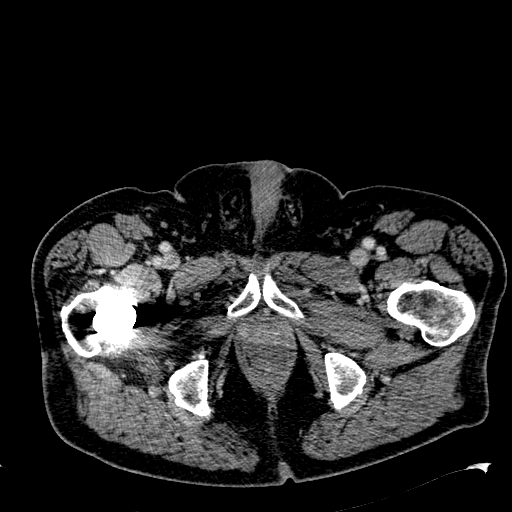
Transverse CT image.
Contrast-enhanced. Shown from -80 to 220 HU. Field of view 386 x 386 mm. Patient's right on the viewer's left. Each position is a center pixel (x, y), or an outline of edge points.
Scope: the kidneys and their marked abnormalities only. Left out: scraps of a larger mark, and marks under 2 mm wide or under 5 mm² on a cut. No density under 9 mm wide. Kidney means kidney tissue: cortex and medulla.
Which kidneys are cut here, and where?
This slice is roughly 18 cm below the level of the kidney and shows no kidney.
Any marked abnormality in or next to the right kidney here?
No.
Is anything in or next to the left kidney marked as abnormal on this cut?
No.